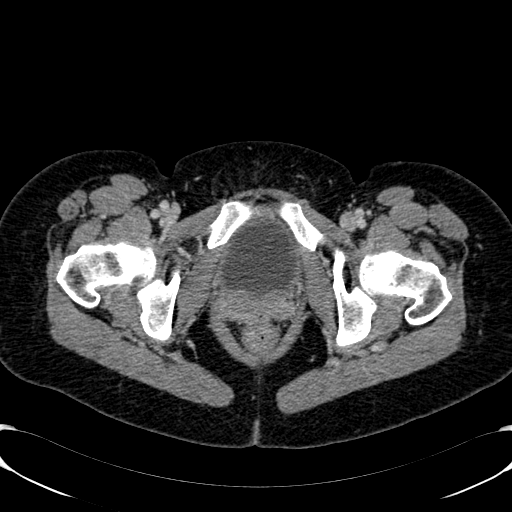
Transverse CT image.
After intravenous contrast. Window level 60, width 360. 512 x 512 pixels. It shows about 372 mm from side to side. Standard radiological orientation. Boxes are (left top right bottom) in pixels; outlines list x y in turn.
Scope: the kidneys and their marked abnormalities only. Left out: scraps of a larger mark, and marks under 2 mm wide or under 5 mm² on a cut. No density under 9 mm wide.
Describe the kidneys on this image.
This slice is about 17 cm below the level of the kidneys and shows no kidney.